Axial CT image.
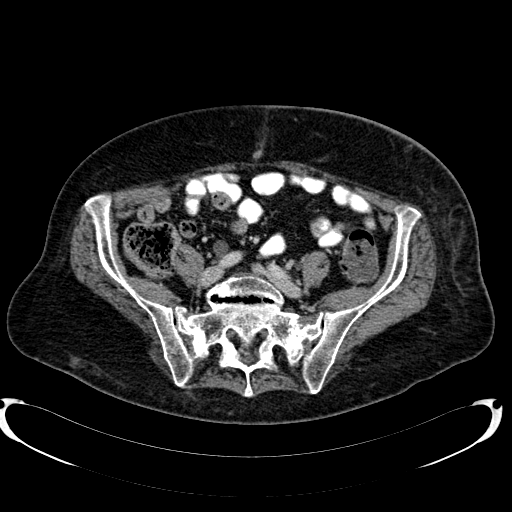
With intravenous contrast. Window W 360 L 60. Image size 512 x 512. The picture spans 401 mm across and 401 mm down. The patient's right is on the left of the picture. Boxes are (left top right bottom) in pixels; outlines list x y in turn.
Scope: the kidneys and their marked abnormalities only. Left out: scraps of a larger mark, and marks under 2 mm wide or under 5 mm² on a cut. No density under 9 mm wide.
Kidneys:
This slice is roughly 5 cm below the level of the kidneys and shows no kidney.